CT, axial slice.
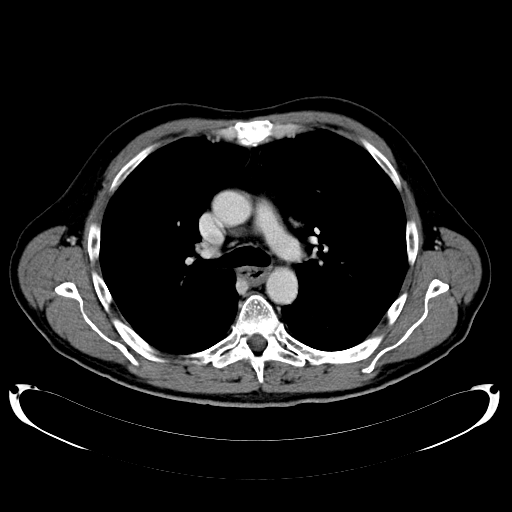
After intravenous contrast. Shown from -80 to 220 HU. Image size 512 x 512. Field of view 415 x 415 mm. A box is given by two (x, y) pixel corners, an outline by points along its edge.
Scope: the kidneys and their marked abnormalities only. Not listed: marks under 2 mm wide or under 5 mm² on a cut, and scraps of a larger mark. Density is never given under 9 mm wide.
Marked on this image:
The slice lies above the level of the kidneys, by about 16 cm; no kidney tissue is cut.